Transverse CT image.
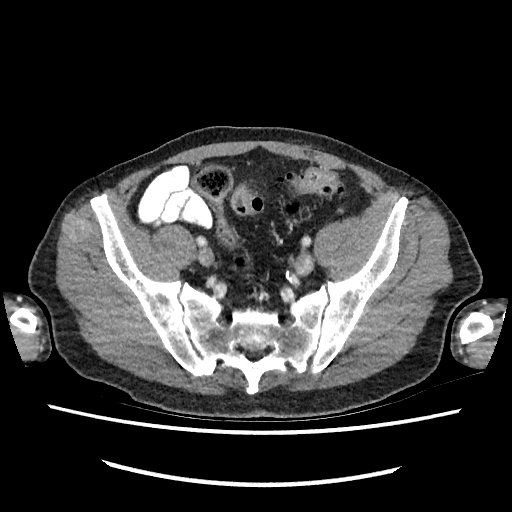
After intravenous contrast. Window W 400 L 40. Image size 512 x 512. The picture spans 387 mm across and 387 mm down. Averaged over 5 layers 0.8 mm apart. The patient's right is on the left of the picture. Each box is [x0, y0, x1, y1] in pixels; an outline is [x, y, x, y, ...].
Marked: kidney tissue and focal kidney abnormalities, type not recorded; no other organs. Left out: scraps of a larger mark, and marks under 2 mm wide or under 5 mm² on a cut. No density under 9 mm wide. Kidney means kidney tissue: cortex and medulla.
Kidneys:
This slice is roughly 11 cm below the level of the kidney and shows no kidney.